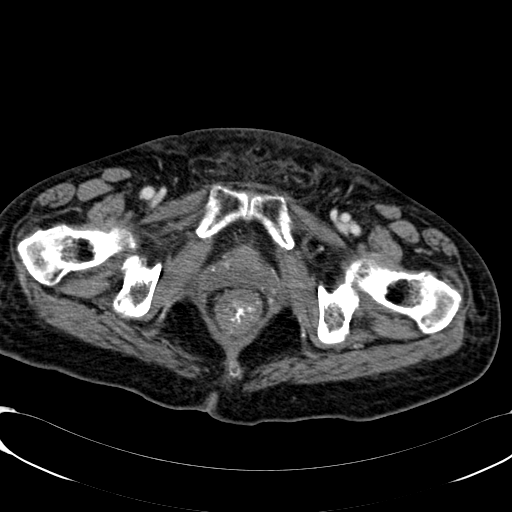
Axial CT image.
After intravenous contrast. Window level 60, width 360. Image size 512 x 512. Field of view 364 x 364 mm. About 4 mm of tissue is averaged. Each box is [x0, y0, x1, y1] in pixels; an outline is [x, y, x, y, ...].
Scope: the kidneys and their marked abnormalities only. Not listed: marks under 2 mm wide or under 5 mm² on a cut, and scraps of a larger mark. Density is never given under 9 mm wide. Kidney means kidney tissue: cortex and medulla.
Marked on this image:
No kidney is on this slice, which lies about 17 cm below the level of the kidneys.